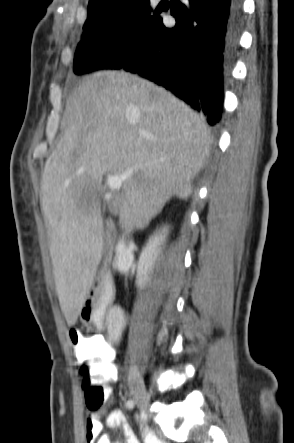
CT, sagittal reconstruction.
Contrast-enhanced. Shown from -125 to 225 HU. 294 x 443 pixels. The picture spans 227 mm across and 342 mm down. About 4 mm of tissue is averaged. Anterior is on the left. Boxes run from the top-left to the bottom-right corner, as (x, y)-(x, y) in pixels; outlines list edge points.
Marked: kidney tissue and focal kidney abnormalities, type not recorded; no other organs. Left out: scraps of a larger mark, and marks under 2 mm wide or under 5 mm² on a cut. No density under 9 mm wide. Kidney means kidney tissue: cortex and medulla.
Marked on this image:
Right kidney tissue: in two parts, outline (111, 307) (121, 307) (124, 311) (123, 312) (123, 316) (125, 321) (125, 326) (121, 334) (121, 339) (118, 342) (112, 342) (109, 339) (109, 334) (107, 331) (108, 310) and outline (166, 227) (169, 228) (169, 231) (166, 235) (166, 239) (160, 244) (158, 248) (158, 251) (154, 258) (153, 268) (150, 270) (150, 273) (146, 277) (145, 285) (138, 286) (137, 285) (140, 279) (138, 276) (138, 267) (140, 264) (141, 252) (150, 243) (150, 238) (160, 228).
No focal lesion is recorded in the right kidney on this cut.